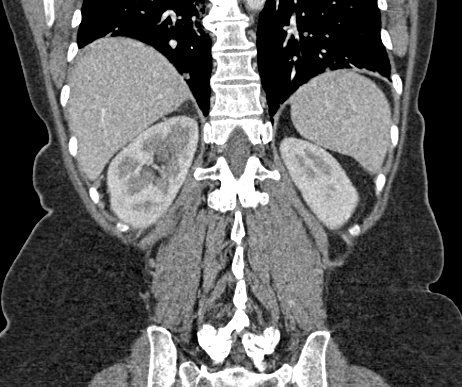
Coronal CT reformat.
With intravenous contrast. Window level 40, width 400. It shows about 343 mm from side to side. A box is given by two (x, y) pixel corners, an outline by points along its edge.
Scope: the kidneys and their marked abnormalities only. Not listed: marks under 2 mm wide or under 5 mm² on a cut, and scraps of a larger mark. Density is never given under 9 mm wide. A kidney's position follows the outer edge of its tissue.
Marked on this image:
Right kidney tissue: outline (180, 115) (186, 115) (193, 119) (196, 122) (198, 129) (196, 148) (193, 158) (187, 170) (186, 177) (181, 182) (170, 206) (161, 219) (145, 230) (141, 231) (135, 229) (132, 225) (120, 219) (117, 216) (115, 210) (110, 205) (107, 169) (119, 152) (143, 132) (163, 120). Left kidney tissue: outline (286, 138) (301, 139) (313, 143) (323, 150) (325, 150) (336, 159) (356, 189) (359, 195) (359, 203) (351, 219) (340, 229) (329, 229) (317, 219) (317, 217) (305, 202) (297, 186) (291, 179) (281, 157) (281, 143).
No focal abnormality is marked in either kidney on this image.